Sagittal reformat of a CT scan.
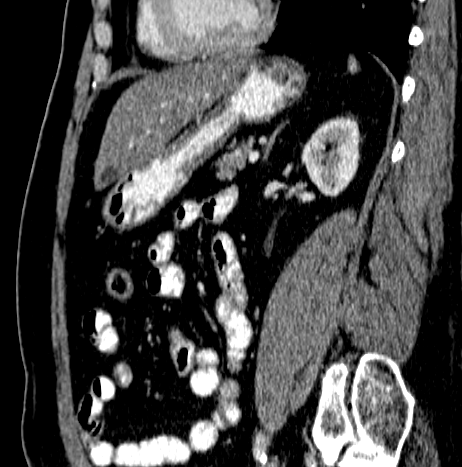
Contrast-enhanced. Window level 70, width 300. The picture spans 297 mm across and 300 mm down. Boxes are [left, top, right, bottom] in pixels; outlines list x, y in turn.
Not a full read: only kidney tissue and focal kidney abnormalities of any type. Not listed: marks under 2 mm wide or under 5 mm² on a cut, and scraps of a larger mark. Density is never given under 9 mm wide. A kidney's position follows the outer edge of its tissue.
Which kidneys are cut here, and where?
Left kidney tissue: outline [336, 117, 352, 117, 356, 121, 358, 141, 355, 174, 346, 189, 339, 196, 332, 198, 327, 194, 324, 194, 310, 178, 311, 174, 306, 165, 302, 161, 302, 154, 303, 150, 306, 148, 307, 143, 312, 139, 321, 124, 324, 124].
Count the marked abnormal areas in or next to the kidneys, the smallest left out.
None.
No focal abnormality is marked in the left kidney on this image.